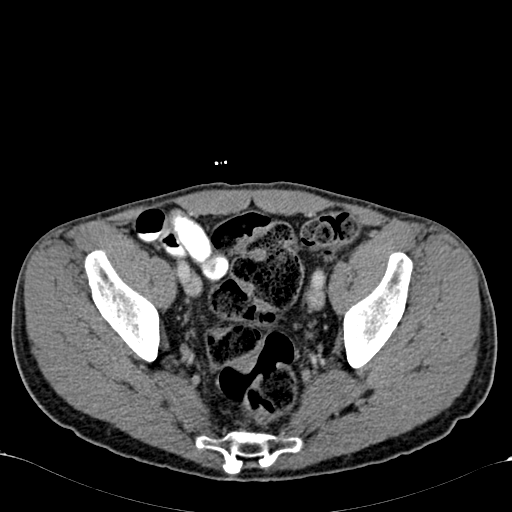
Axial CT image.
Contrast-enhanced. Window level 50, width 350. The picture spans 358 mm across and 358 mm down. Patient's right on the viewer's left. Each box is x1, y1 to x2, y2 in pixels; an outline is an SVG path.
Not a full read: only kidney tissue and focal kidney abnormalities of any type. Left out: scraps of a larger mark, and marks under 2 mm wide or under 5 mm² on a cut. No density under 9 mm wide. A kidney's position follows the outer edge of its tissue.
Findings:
No kidney is on this slice, which lies about 12 cm below the level of the kidney.